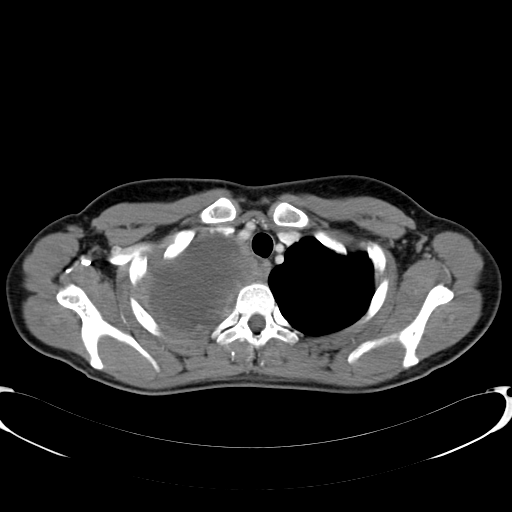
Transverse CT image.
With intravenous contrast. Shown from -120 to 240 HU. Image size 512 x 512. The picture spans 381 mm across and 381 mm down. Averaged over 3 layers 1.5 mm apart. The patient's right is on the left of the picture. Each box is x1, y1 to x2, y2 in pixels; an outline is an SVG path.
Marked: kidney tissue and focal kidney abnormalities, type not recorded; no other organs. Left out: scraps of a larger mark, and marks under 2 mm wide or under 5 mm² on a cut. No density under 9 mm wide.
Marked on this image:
No kidney is on this slice, which lies about 22 cm above the level of the kidneys.